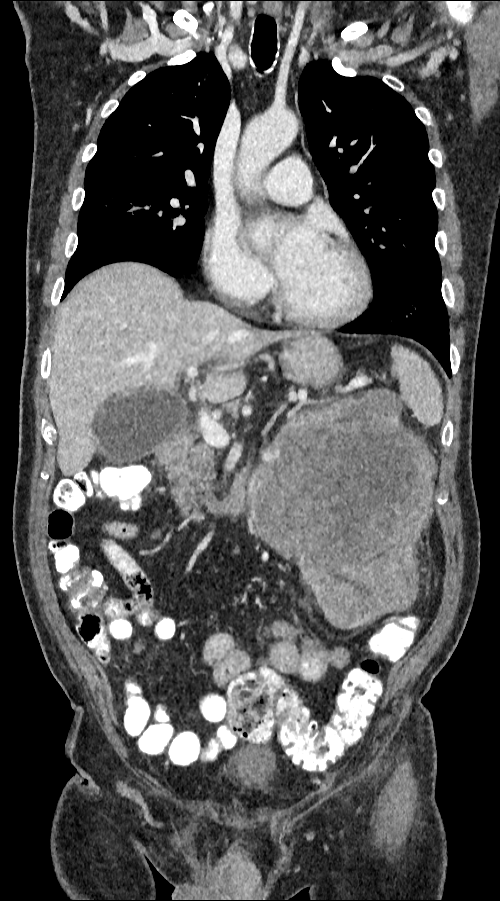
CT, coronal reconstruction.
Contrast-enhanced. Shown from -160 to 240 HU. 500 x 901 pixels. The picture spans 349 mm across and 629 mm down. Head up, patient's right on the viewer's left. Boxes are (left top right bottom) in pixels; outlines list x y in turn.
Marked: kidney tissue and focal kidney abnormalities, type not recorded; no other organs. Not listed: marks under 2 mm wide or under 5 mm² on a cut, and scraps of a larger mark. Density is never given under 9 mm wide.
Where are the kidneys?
The right kidney is not seen on this cut. On the left, this cut meets only the lesion; it joins the kidney tissue on other slices.
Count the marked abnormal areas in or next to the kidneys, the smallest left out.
One.
- 169 x 127 mm lesion of the left kidney, outline (373 389 387 390 395 395 400 403 401 409 401 415 398 418 403 424 405 424 412 432 414 432 423 441 429 459 435 465 435 469 431 476 433 479 433 485 430 494 430 502 425 527 416 552 416 591 418 593 411 607 404 611 388 612 380 615 376 620 364 625 347 629 337 628 318 609 315 602 313 590 305 580 305 577 298 565 294 562 286 560 277 552 276 548 270 545 265 537 259 532 253 505 251 502 252 487 258 476 263 461 267 455 267 451 265 447 267 447 270 442 279 435 285 426 290 423 300 413 325 403 334 402 337 400 351 397 359 397 364 395 367 391); attenuation near 55 HU.